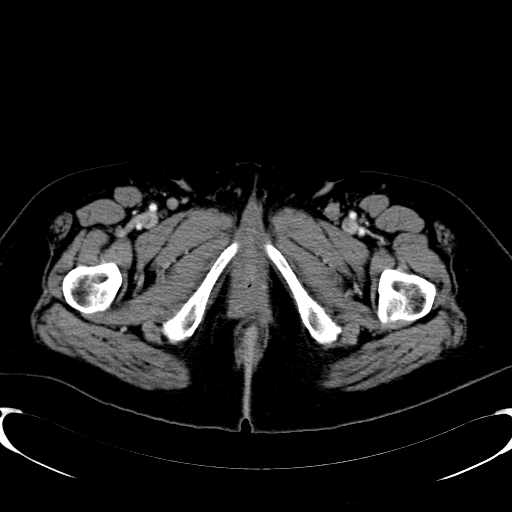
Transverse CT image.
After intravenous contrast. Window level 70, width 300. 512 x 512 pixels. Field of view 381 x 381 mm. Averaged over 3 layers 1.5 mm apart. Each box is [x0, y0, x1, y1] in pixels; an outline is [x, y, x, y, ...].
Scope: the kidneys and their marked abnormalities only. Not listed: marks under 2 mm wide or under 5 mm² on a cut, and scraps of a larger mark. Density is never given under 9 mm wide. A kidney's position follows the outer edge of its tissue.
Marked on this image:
The slice lies below the level of the kidneys, by about 21 cm; no kidney tissue is cut.